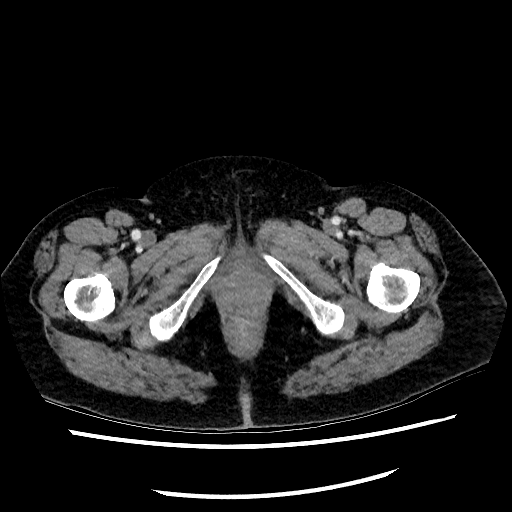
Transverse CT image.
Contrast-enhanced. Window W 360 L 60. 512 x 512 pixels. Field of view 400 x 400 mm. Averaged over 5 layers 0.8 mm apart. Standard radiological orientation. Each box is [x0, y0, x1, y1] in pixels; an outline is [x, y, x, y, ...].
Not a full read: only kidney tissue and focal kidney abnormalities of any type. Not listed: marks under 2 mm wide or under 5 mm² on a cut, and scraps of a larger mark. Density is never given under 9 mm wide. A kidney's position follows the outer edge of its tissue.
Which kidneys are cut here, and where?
No kidney is on this slice, which lies roughly 18 cm below the level of the kidneys.
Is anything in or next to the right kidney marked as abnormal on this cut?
No.
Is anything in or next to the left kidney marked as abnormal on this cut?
No.